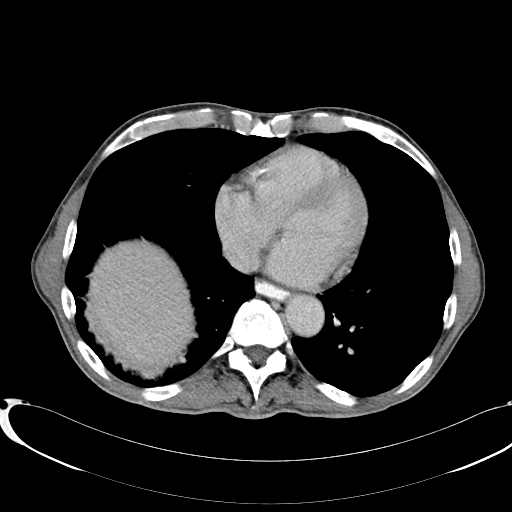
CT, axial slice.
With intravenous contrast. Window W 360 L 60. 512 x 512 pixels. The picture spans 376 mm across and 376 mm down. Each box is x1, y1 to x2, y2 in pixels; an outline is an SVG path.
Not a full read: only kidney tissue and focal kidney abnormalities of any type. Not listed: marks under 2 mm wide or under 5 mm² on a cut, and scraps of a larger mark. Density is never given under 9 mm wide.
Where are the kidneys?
No kidney is on this slice, which lies roughly 7 cm above the level of the kidneys.
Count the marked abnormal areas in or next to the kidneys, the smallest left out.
None.